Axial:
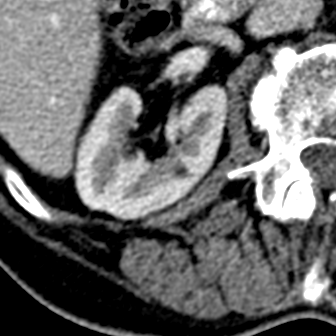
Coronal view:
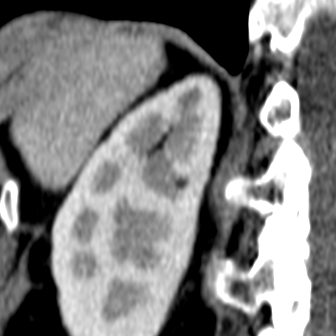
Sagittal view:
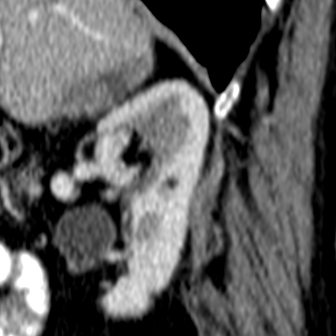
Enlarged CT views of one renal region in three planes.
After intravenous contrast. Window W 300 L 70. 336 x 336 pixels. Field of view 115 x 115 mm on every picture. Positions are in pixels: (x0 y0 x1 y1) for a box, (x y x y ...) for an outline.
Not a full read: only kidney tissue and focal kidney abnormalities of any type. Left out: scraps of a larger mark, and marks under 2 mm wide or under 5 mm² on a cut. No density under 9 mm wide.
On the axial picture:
The right renal parenchyma is at (73 82 229 223).
Right renal abnormality, at (174 163 189 179); smaller than 5 mm in this plane.
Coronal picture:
Right kidney tissue: (48 72 223 335).
Right renal abnormality, at (174 174 189 191); smaller than 5 mm in this plane.
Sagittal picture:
Right kidney (92 77 211 320).
- Abnormality of the right kidney, at (164 175 179 191); under 5 mm on this cut.
Axial (174 163 189 179), coronal (174 174 189 191) and sagittal (164 175 179 191) show the same abnormality: right kidney, medial part, at the junction of the middle third and upper third, under 5 mm on the axial cut.